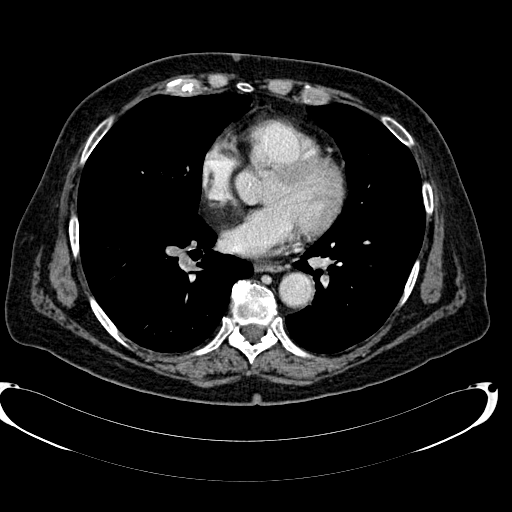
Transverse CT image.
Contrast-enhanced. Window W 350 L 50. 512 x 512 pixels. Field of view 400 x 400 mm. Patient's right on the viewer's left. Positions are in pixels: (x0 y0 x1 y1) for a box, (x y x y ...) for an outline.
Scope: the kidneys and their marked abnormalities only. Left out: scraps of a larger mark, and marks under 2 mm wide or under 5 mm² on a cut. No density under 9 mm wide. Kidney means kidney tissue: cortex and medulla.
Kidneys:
This slice is roughly 12 cm above the level of the kidneys and shows no kidney.